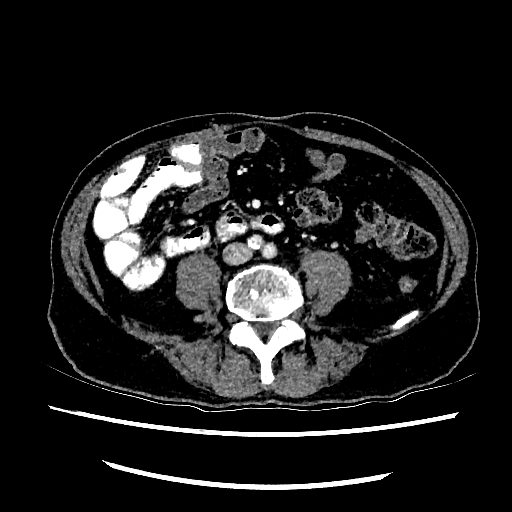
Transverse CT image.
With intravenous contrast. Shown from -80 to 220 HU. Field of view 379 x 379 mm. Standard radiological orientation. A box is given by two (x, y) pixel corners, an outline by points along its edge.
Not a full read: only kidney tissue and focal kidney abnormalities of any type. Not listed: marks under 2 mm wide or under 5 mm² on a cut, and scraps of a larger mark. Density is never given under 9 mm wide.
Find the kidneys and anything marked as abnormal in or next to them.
The slice lies below the level of the kidneys, by roughly 3 cm; no kidney tissue is cut.